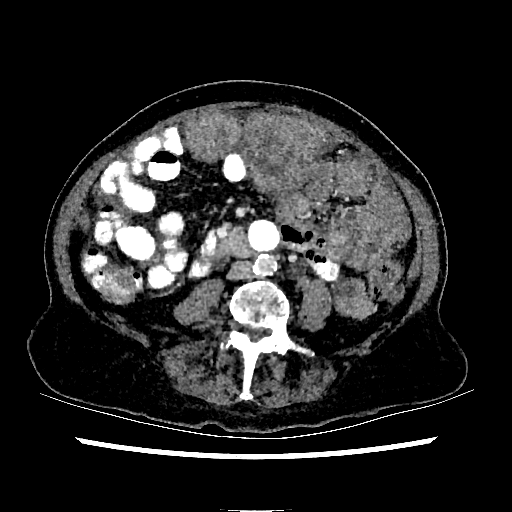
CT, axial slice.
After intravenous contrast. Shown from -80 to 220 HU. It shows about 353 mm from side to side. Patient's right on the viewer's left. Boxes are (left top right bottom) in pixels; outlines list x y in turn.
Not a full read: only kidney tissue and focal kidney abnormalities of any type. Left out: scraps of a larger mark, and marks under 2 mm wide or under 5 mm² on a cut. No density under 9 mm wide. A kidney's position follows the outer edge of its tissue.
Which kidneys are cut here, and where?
No kidney is on this slice, which lies less than 3 cm below the level of the kidneys.
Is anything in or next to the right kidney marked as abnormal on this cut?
No.
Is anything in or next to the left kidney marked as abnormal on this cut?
No.